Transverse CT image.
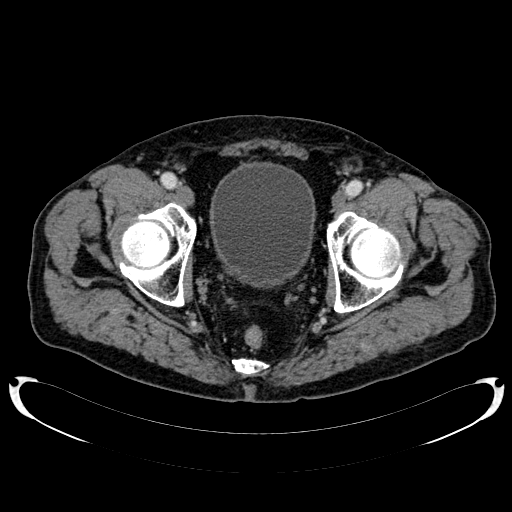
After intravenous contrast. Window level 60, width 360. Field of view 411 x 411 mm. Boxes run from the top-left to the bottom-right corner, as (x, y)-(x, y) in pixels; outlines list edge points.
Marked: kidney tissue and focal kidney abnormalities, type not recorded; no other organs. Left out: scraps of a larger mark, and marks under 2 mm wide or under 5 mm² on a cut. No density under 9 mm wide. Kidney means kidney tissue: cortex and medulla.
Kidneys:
The slice lies below the level of the kidneys, by about 13 cm; no kidney tissue is cut.